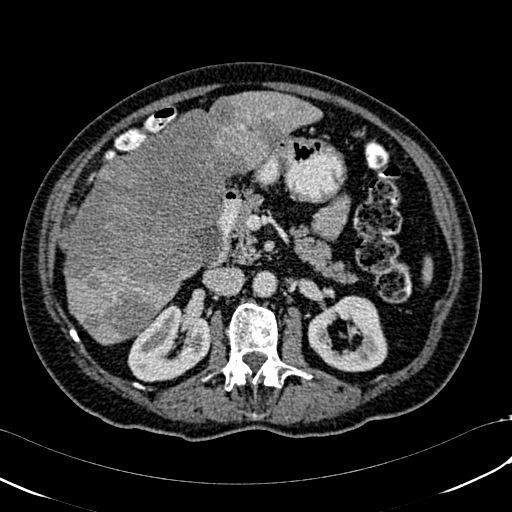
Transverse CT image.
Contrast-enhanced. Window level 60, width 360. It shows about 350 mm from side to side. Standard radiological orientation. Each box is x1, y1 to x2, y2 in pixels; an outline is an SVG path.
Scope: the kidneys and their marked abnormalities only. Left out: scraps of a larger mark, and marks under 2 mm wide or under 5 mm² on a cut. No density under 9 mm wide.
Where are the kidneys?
Right kidney x1=127 y1=305 x2=213 y2=384; the slice crosses its mid portion. Left kidney tissue: x1=306 y1=293 x2=390 y2=374.
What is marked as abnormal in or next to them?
No lesion is recorded in either kidney on this cut.